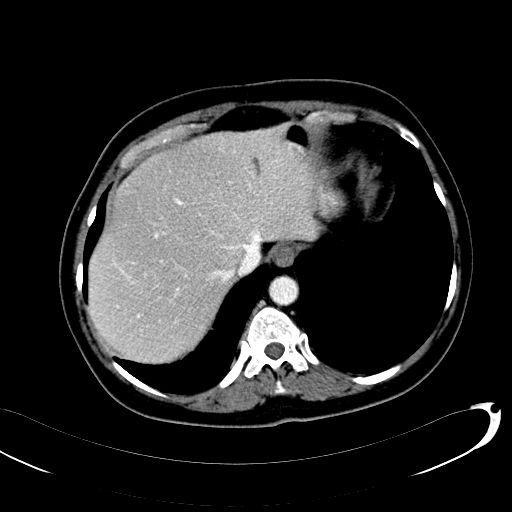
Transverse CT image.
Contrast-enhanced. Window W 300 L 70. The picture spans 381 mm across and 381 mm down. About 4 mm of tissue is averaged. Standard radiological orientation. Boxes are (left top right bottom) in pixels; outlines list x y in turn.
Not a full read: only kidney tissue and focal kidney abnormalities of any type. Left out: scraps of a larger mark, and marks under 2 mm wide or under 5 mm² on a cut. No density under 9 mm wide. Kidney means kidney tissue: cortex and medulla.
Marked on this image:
No kidney is on this slice, which lies roughly 6 cm above the level of the kidneys.